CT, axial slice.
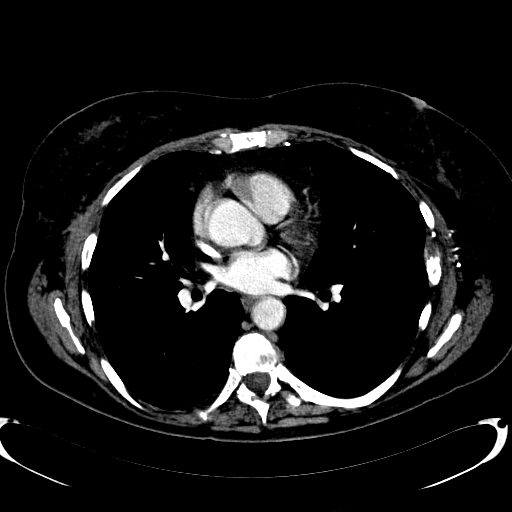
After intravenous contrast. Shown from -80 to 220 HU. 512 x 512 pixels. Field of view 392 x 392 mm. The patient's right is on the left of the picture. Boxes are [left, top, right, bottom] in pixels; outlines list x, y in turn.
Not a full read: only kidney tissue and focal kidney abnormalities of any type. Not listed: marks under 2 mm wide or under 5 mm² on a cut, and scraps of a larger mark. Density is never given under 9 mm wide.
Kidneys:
No kidney is on this slice, which lies roughly 14 cm above the level of the kidneys.